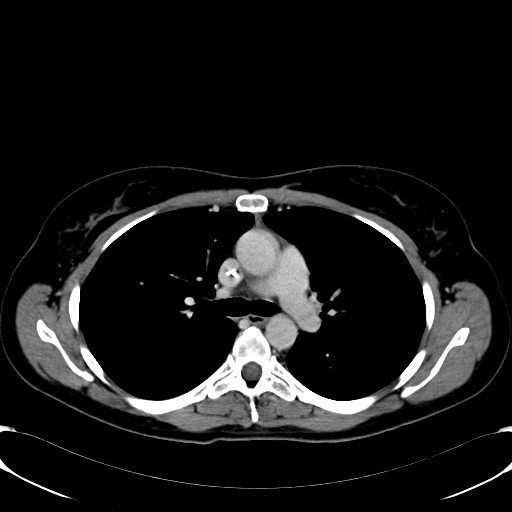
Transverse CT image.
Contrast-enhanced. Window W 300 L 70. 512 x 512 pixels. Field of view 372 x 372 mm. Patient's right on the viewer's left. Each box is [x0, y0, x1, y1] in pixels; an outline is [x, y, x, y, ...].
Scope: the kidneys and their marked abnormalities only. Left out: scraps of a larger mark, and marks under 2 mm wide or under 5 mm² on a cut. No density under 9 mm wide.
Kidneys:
The slice lies above the level of the kidneys, by roughly 13 cm; no kidney tissue is cut.